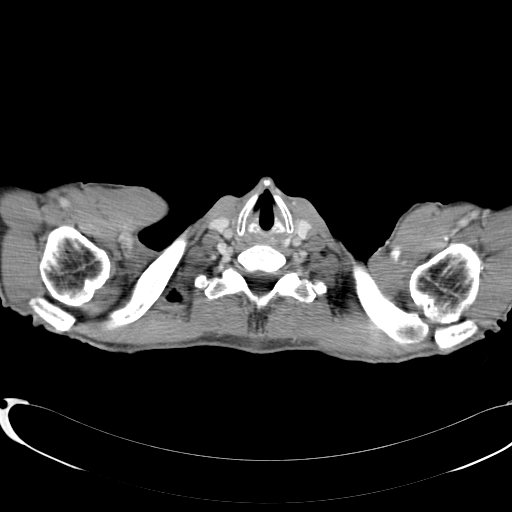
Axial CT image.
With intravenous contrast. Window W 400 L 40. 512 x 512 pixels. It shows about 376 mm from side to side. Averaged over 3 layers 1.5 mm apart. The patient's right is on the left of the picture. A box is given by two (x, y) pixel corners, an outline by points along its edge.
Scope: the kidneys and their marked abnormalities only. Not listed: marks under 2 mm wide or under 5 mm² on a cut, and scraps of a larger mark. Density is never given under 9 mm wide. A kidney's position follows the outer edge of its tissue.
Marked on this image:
This slice is roughly 28 cm above the level of the kidneys and shows no kidney.